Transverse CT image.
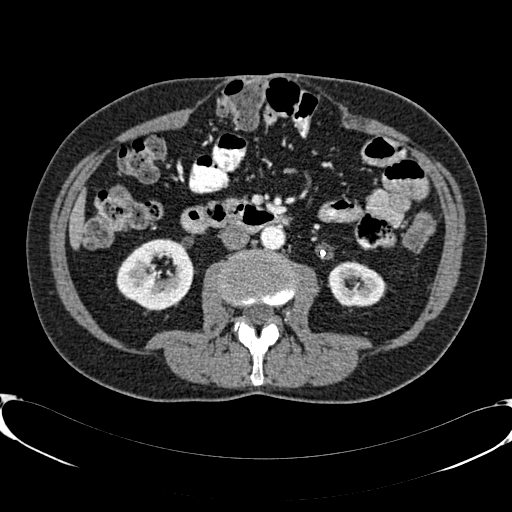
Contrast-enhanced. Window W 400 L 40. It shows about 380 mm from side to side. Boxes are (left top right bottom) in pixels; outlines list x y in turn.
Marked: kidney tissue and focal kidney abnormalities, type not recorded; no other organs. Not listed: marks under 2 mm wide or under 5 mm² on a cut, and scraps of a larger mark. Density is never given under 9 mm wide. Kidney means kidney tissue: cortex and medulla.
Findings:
Right kidney tissue: outline (156 240 172 241 173 243 182 245 191 263 192 261 193 268 194 266 194 277 190 285 190 288 185 296 175 305 162 310 146 309 145 307 137 303 135 300 127 298 120 291 117 284 118 272 124 261 136 249 146 244 146 242). Left kidney tissue: outline (347 262 355 262 364 265 365 267 372 269 381 276 385 283 385 291 384 295 381 297 379 302 374 303 371 306 345 306 342 305 340 301 335 298 329 286 329 276 331 269 337 267 342 263), at the level of its lower pole.
No focal lesion is recorded in either kidney on this cut.